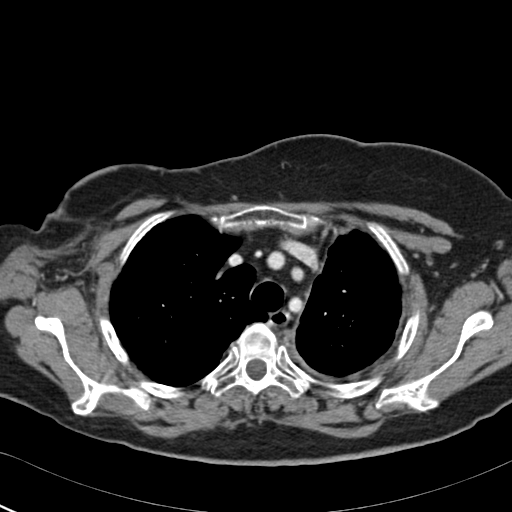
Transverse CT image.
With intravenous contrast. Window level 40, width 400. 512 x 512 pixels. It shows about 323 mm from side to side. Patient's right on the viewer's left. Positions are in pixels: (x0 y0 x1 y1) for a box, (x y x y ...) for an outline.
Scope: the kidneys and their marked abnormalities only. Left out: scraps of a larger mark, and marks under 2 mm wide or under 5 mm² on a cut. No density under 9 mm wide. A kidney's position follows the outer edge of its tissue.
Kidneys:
No kidney is on this slice, which lies roughly 21 cm above the level of the kidneys.